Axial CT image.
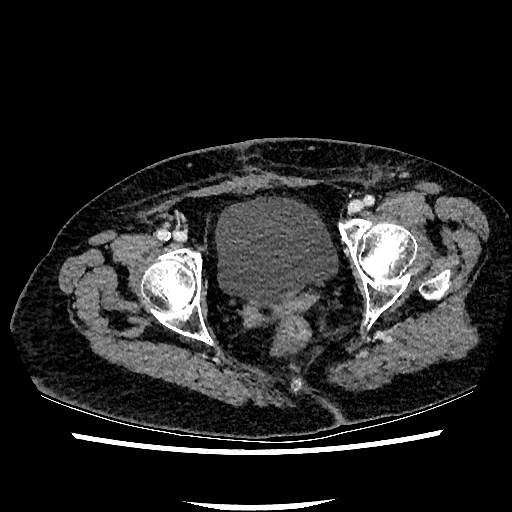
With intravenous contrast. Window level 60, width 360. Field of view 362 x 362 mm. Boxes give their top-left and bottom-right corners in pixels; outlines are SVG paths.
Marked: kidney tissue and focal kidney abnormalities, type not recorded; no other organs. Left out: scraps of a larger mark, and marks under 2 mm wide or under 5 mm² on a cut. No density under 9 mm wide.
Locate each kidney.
No kidney is on this slice, which lies roughly 15 cm below the level of the kidneys.
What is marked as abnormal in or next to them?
None.